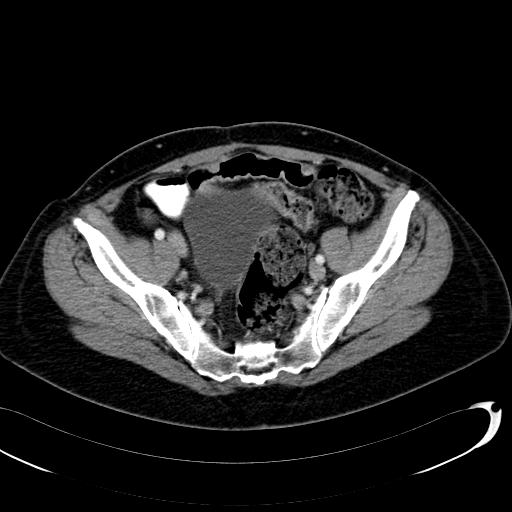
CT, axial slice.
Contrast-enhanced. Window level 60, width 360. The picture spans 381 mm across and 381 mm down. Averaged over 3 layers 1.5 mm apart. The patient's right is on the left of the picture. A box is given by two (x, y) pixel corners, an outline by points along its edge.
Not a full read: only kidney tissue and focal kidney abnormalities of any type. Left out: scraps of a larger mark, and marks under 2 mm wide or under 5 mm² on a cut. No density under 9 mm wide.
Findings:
No kidney is on this slice, which lies about 9 cm below the level of the kidneys.